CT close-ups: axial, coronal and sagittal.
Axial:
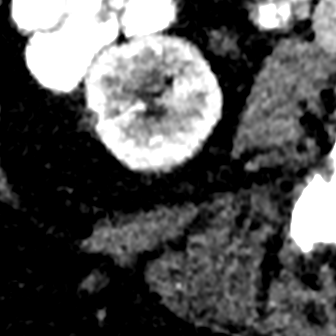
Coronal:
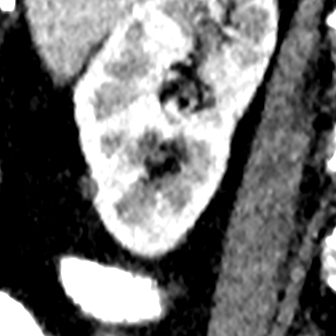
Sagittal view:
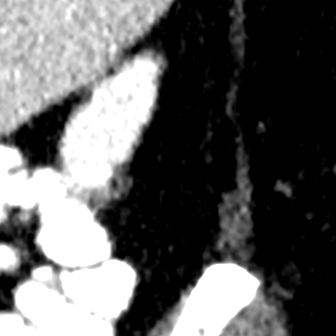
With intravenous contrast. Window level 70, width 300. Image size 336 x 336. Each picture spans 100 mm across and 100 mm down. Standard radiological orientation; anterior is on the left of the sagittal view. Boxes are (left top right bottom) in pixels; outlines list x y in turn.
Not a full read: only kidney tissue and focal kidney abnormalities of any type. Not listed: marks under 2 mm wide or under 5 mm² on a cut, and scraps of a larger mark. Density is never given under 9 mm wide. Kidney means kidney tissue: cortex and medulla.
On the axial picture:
Right kidney tissue: outline (155 34 169 35 177 39 184 39 190 43 212 69 222 90 222 100 221 113 211 133 192 155 168 169 153 172 141 171 121 163 107 149 101 134 96 129 98 114 87 106 87 75 95 60 110 47 116 46 132 36), cut through its lower pole.
The right kidney has a focal lesion of 9 x 6 mm, lateral part, at (79 106 101 140).
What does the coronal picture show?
Right kidney tissue: outline (149 0 275 0 278 9 278 25 275 33 275 47 253 100 235 127 227 166 218 186 190 229 170 249 158 256 144 258 128 249 110 232 91 200 98 192 98 183 88 174 87 156 81 146 79 127 74 113 74 94 111 36) (partly outside the picture).
7 x 6 mm focal lesion of the right kidney, lateral lower pole, at (78 173 101 200).
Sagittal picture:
Right kidney tissue: outline (144 52 155 53 159 61 160 77 157 103 141 127 126 171 123 174 116 175 109 181 107 187 109 198 106 200 84 199 67 182 60 164 64 127 76 109 88 102 100 85).
Right renal focal lesion, at (80 90 94 105); under 5 mm on this cut. The right kidney has a focal lesion of 8 x 7 mm, lower pole, at (105 172 135 201).
The focal lesion at (79 106 101 140) (axial), (78 173 101 200) (coronal) and (105 172 135 201) (sagittal) is one and the same: right kidney, lateral lower pole, 6 x 9 x 7 mm (transverse x AP x craniocaudal).